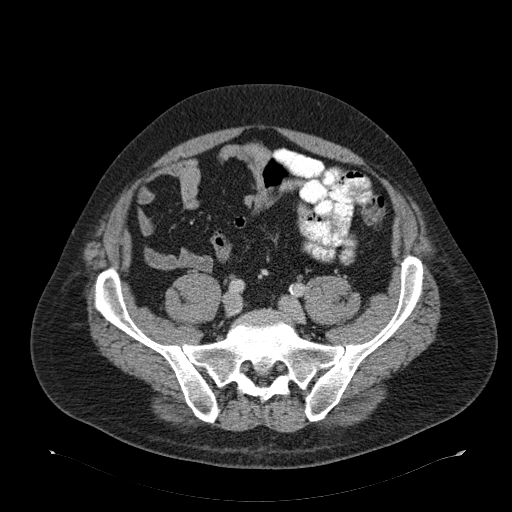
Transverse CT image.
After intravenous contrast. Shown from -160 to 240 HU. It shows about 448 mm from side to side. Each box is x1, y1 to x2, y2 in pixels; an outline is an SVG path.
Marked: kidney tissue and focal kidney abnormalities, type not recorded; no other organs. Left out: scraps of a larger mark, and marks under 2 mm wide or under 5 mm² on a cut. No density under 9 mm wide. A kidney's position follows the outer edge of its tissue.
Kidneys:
This slice is roughly 9 cm below the level of the kidneys and shows no kidney.